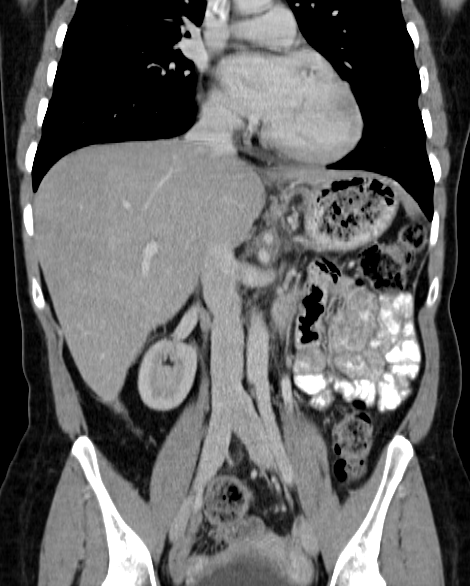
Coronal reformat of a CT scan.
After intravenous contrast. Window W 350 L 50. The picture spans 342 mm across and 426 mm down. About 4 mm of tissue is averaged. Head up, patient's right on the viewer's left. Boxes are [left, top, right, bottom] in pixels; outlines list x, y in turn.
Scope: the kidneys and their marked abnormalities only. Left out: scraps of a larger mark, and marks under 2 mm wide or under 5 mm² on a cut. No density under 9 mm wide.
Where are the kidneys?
Right kidney tissue: outline [166, 341, 170, 341, 175, 344, 185, 343, 192, 345, 197, 355, 197, 368, 194, 384, 186, 396, 184, 402, 171, 411, 157, 411, 155, 409, 149, 409, 140, 397, 140, 391, 137, 387, 138, 373, 142, 363, 142, 359, 150, 347, 155, 343]. No left kidney on this image.
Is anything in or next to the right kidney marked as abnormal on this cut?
No. No abnormality is recorded in the right kidney on this cut.
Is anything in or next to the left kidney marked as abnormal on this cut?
No.